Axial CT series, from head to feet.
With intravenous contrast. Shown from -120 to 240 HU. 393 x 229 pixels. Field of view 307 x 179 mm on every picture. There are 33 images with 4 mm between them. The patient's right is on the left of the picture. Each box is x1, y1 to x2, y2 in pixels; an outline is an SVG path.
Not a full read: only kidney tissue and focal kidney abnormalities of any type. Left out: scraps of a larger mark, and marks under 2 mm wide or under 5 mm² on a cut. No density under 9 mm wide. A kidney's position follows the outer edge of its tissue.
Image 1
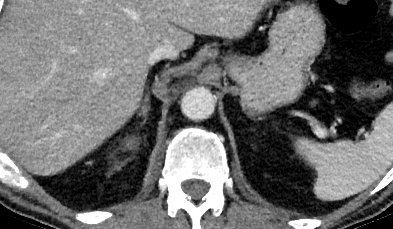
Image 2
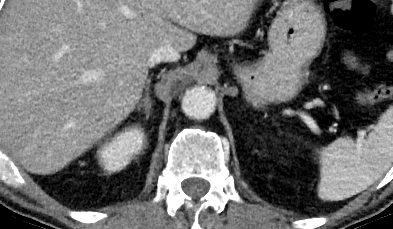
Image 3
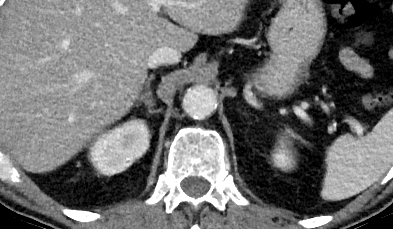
The right kidney comes into view on image 1. Left kidney: first seen on image 3. Image 3: right kidney x1=87 y1=118 x2=151 y2=177 and left kidney x1=270 y1=134 x2=297 y2=172. No abnormality is marked on images 1 to 3.
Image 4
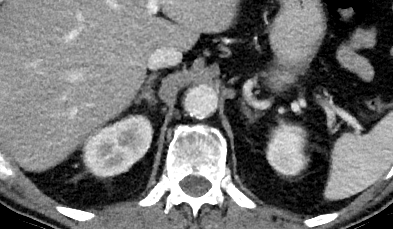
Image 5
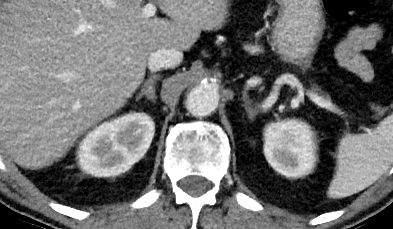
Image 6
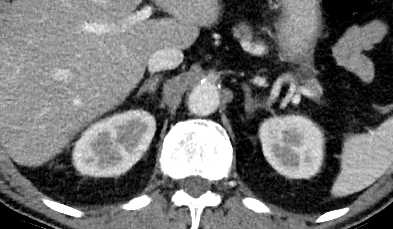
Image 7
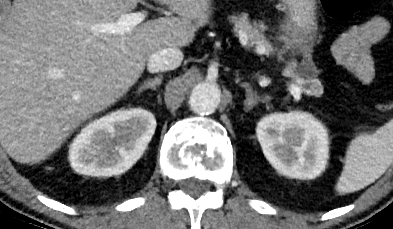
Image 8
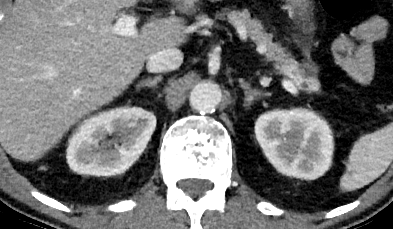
Image 5: right kidney x1=75 y1=111 x2=156 y2=179 and left kidney x1=262 y1=118 x2=319 y2=181. No abnormality is marked on images 4 to 8.
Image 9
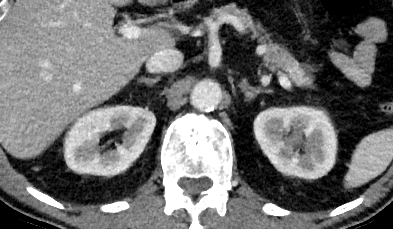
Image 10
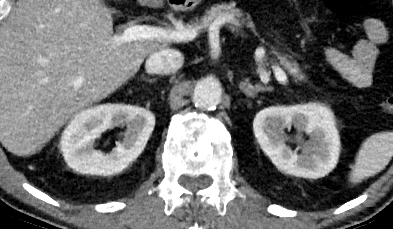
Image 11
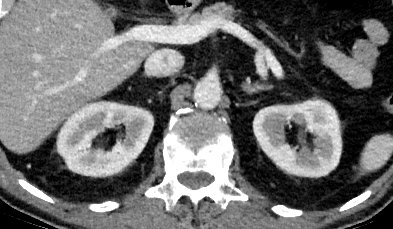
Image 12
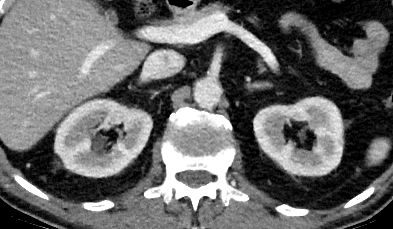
Image 11: right kidney x1=55 y1=100 x2=156 y2=179 and left kidney x1=251 y1=97 x2=344 y2=179. Abnormality of the left kidney, lateral middle third, 9 by 4 mm, seen on image 12, x1=338 y1=137 x2=344 y2=143.
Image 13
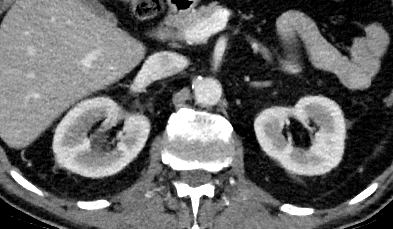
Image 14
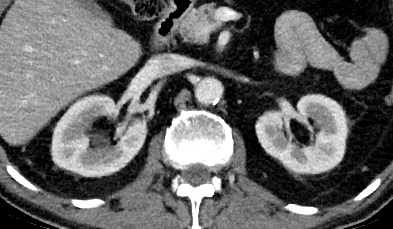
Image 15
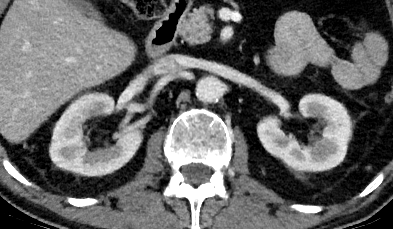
On image 14, right kidney x1=50 y1=93 x2=150 y2=178 and left kidney x1=253 y1=92 x2=349 y2=175.
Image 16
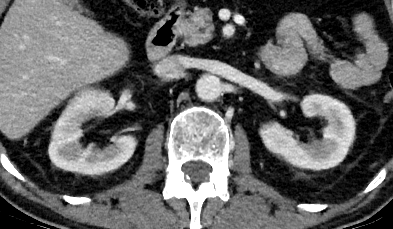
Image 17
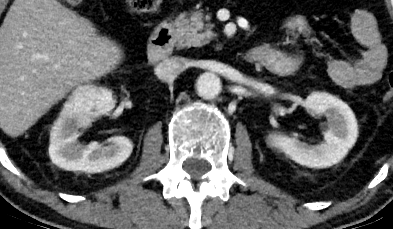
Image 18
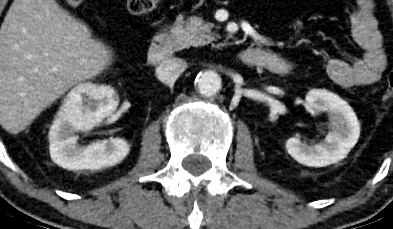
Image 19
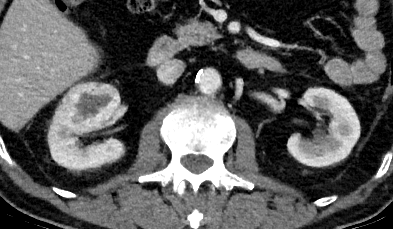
On image 18, right kidney x1=47 y1=82 x2=132 y2=173 and left kidney x1=283 y1=87 x2=362 y2=169. Abnormality of the right kidney, anteromedial middle third, 6 by 5 mm, seen on image 18, x1=113 y1=93 x2=119 y2=101. A further abnormality on the right goes on past image 19.
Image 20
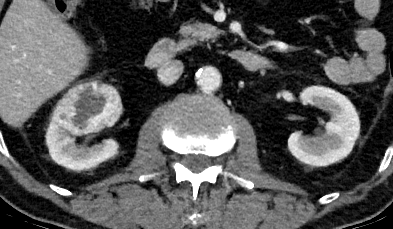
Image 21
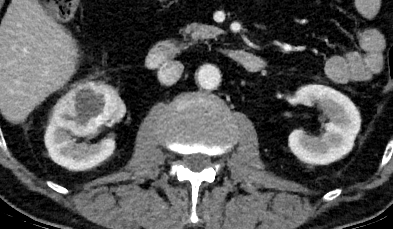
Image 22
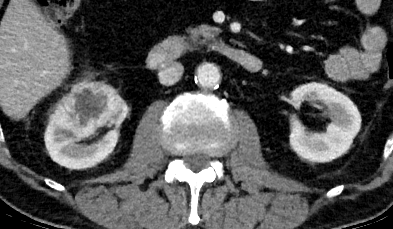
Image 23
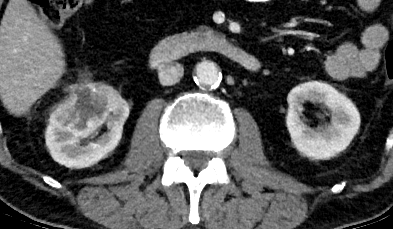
On image 22, right kidney x1=42 y1=79 x2=130 y2=171 and left kidney x1=288 y1=81 x2=363 y2=164. An abnormality on the right continues beyond image 23.
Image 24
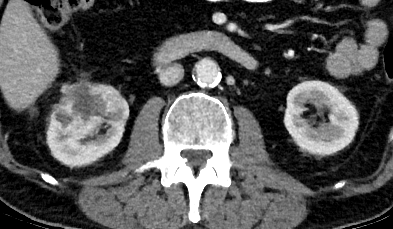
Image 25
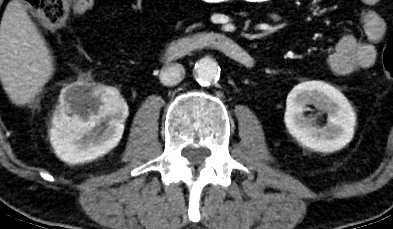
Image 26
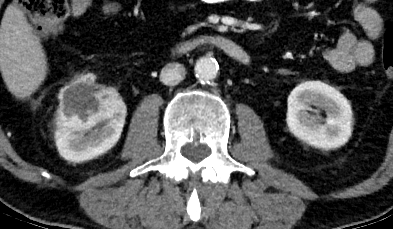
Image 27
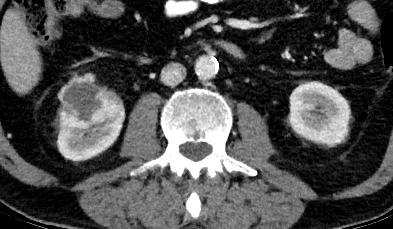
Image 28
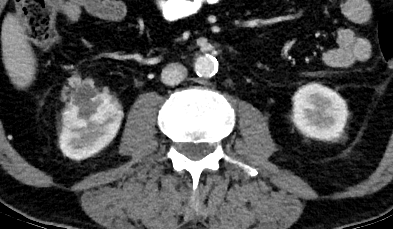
Image 24: right kidney outline M85 83H98L114 89L120 95V97L123 100H125L128 104L129 116L125 123L121 139L116 147L103 157L92 163L83 165H68L58 161L53 155L48 144L49 123L56 105L60 102V99L62 101V100L63 87L65 85H73L70 90V95L73 99V113L78 116L80 115L84 121L87 120L91 116L100 115L109 120H118L123 113L121 110L117 113L107 112L105 110L106 104L101 97L97 94L93 95Z and left kidney x1=282 y1=78 x2=361 y2=158. An abnormality on the right continues beyond image 28.
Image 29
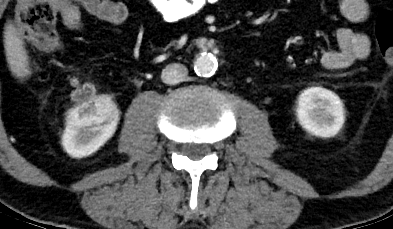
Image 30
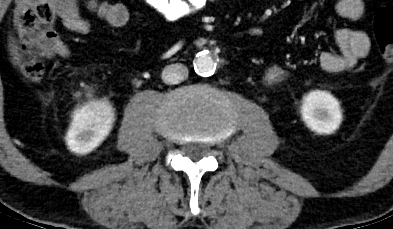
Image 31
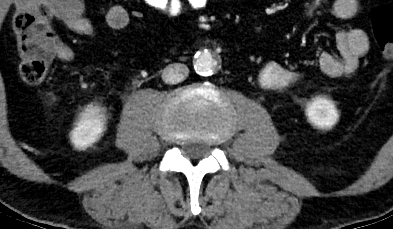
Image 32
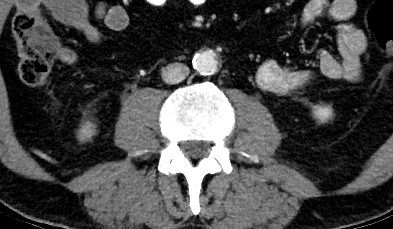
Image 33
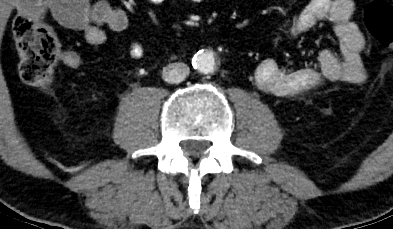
Image 32: right kidney x1=75 y1=118 x2=100 y2=143 and left kidney x1=310 y1=101 x2=335 y2=126. Abnormality of the right kidney, anterior lower third, 41 by 31 mm, on images 18 to 29, widest on image 23 at outline M85 87L90 88L94 94L102 95L107 101L108 104L106 107L107 109L103 115L101 117H95L88 120L85 125L86 128L83 130H77L73 124L66 126L64 123L65 122L64 120H62L59 122L58 117L62 116L63 118H65L66 113L68 112H67L68 108L74 105L77 99L76 96L77 95L74 91L77 89L81 90Z; mean about 35 HU, lower than the kidney tissue beside it (about 115 HU). Left kidney: last seen on image 32. The right kidney ends on image 32.
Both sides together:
Right kidney: about 13 cm long, about 270 mL of kidney tissue, two marked abnormalities.
Left kidney: about 13.5 cm long, about 240 mL of kidney tissue, one marked abnormality seen on these images.